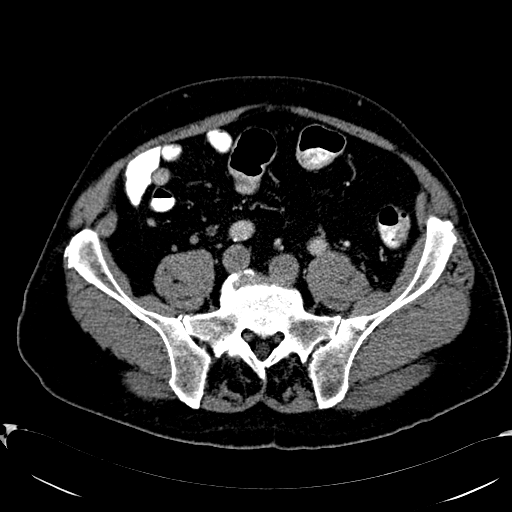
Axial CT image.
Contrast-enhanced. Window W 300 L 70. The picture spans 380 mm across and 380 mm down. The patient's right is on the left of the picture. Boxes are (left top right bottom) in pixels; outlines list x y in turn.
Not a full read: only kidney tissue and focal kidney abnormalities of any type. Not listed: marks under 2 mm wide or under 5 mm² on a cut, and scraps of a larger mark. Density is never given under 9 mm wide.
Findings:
This slice is about 8 cm below the level of the kidney and shows no kidney.